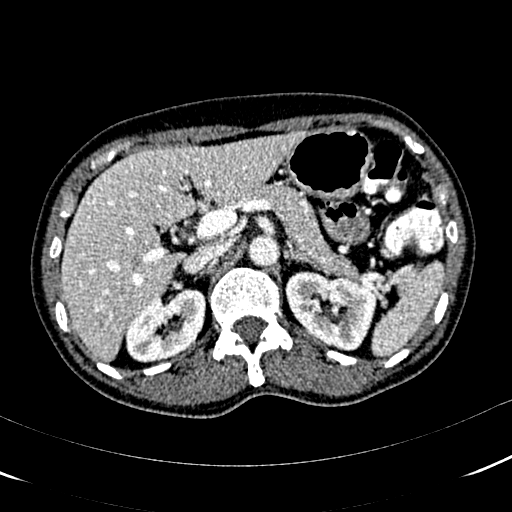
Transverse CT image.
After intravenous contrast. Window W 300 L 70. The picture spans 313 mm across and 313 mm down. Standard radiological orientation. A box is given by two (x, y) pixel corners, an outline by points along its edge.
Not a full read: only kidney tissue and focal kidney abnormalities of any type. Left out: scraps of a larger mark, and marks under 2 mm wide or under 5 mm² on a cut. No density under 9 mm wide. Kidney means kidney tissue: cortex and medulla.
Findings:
Right kidney tissue: outline (186, 290) (195, 290) (196, 292) (200, 293) (205, 297) (206, 301) (205, 318) (204, 316) (203, 325) (194, 342) (185, 351) (176, 356) (172, 356) (151, 363) (134, 360) (136, 358) (130, 354) (128, 346) (128, 332) (131, 324) (137, 315) (145, 307) (158, 299) (161, 300) (162, 304) (164, 304) (166, 300) (166, 303) (169, 304) (172, 299) (176, 298) (177, 295), at the level of its upper pole. Left kidney tissue: outline (303, 272) (317, 273) (318, 275) (321, 275) (323, 278) (327, 280) (347, 279) (355, 281) (375, 293) (376, 307) (374, 311) (374, 316) (362, 343) (355, 349) (356, 350) (344, 351) (340, 350) (338, 347) (334, 345) (327, 344) (320, 338) (310, 333) (294, 316) (287, 298) (287, 293) (285, 290) (286, 284) (291, 276).
No focal lesion is recorded in either kidney on this cut.